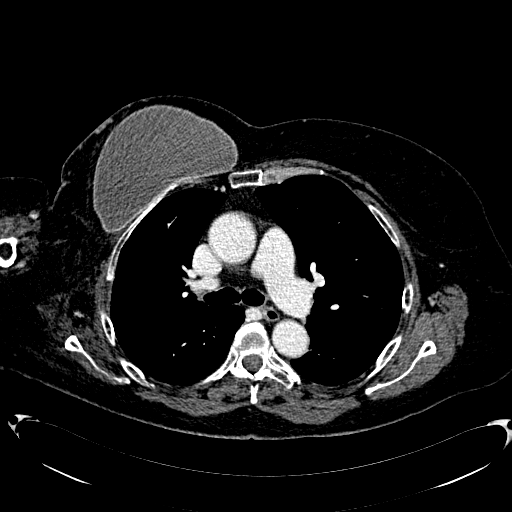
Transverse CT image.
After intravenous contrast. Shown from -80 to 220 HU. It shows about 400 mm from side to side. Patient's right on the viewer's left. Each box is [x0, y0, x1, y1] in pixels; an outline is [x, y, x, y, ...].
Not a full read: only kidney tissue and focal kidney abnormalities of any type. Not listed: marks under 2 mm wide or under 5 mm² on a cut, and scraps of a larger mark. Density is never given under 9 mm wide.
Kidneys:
No kidney is on this slice, which lies about 17 cm above the level of the kidneys.